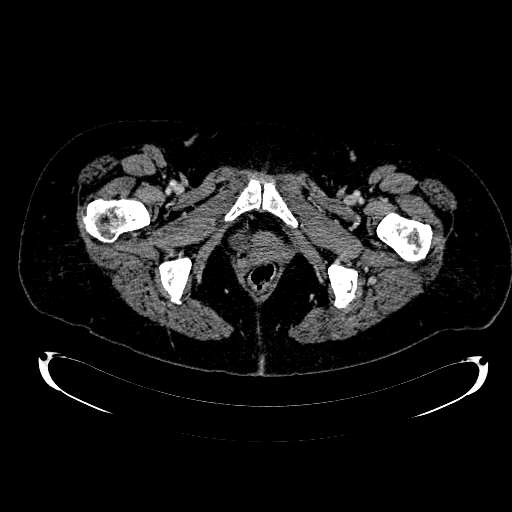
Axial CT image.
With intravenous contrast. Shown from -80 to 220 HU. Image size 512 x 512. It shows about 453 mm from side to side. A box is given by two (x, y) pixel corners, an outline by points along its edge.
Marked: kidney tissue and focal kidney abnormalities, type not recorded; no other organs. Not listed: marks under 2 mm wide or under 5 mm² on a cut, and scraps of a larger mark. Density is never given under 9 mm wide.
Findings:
No kidney is on this slice, which lies roughly 19 cm below the level of the kidneys.